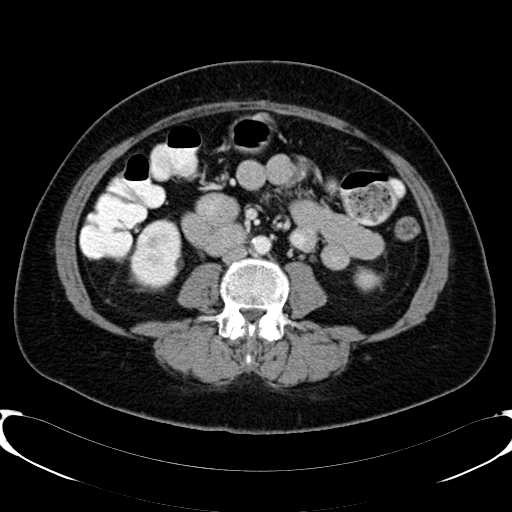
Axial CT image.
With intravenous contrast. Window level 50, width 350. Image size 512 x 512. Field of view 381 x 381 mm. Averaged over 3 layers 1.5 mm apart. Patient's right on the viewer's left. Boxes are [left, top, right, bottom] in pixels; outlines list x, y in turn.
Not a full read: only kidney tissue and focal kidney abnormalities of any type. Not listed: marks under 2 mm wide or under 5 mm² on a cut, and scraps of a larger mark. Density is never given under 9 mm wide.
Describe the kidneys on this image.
Right kidney [131, 219, 183, 289]. Left kidney [353, 268, 384, 292]; the slice crosses its lower third.
| Finding and side | Description | Size on this cut | Attenuation | Position |
|---|---|---|---|---|
| focal lesion, right kidney | medial part | 9 mm | - | [174, 257, 186, 271] |
No focal abnormality is marked in the left kidney on this image.